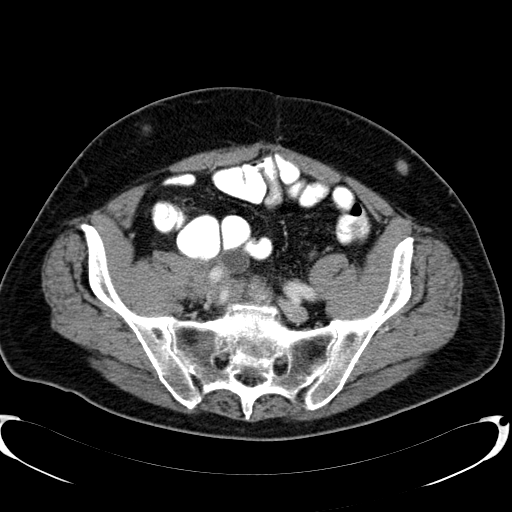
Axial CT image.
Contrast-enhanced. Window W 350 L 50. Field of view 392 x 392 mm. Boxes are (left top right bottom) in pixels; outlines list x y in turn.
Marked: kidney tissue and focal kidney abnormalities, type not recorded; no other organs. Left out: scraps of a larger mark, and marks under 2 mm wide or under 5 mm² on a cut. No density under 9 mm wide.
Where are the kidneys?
This slice is roughly 7 cm below the level of the kidneys and shows no kidney.
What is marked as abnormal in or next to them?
None.